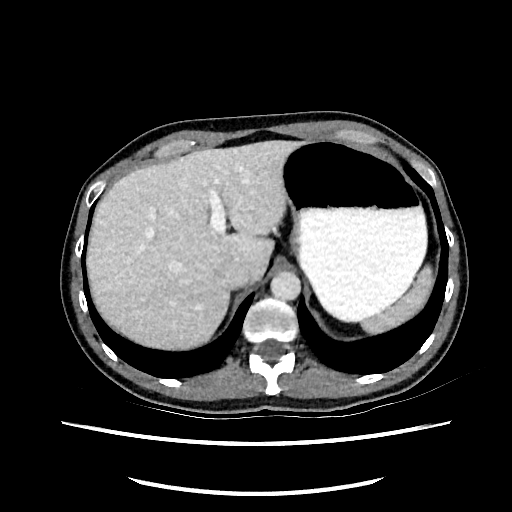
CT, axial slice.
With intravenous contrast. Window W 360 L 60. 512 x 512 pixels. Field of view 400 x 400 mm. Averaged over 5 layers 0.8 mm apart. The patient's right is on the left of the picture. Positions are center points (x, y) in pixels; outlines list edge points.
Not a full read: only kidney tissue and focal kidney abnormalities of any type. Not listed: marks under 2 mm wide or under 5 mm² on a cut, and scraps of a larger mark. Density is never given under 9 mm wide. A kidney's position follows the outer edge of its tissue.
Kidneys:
The slice lies above the level of the kidneys, by less than 3 cm; no kidney tissue is cut.